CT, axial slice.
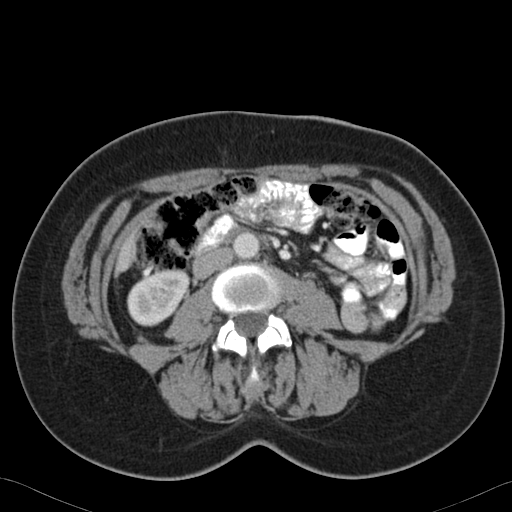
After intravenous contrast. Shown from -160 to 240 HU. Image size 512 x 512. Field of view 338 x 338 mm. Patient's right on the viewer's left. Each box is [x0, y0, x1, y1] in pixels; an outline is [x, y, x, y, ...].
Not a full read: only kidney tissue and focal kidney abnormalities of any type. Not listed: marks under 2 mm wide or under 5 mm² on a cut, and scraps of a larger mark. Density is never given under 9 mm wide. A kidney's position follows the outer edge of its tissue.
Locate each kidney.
Right kidney tissue: outline [167, 269, 177, 269, 183, 272, 188, 277, 188, 287, 186, 293, 178, 303, 175, 310, 165, 320, 155, 325, 143, 326, 133, 318, 129, 311, 129, 294, 131, 290, 139, 282], cut through its lower third. No left kidney on this image.
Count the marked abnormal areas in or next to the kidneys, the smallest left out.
None.
The right kidney shows no marked lesion here.